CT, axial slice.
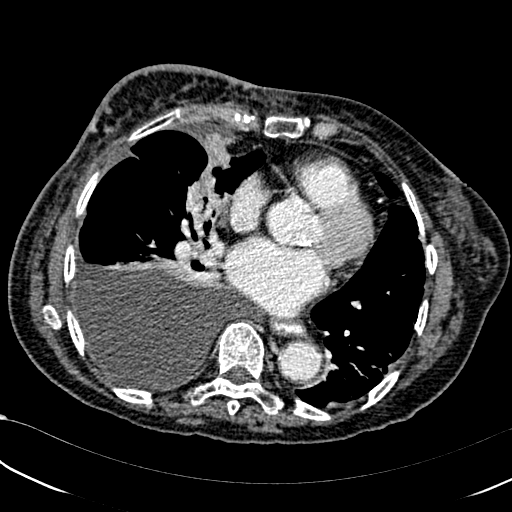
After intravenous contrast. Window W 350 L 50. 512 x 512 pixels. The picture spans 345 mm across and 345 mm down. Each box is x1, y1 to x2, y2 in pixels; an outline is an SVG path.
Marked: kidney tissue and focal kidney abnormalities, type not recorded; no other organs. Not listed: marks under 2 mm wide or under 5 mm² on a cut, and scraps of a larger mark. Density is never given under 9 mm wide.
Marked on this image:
The slice lies above the level of the kidney, by roughly 9 cm; no kidney tissue is cut.